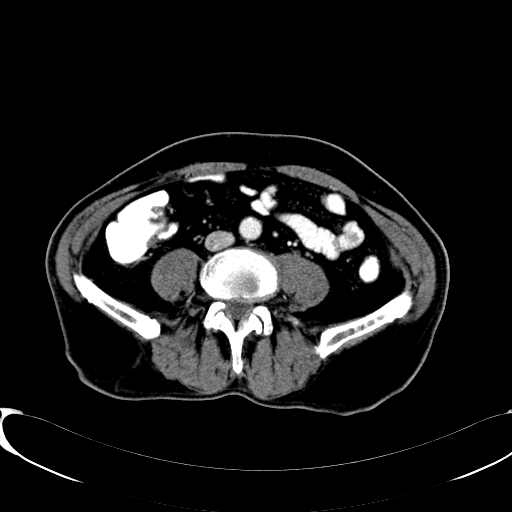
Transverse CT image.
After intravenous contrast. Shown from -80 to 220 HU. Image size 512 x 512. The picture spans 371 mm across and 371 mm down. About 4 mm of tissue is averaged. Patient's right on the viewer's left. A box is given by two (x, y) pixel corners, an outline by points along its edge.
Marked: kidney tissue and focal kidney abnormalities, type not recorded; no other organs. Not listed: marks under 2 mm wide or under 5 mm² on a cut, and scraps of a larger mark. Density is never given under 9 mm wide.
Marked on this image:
This slice is roughly 4 cm below the level of the kidneys and shows no kidney.